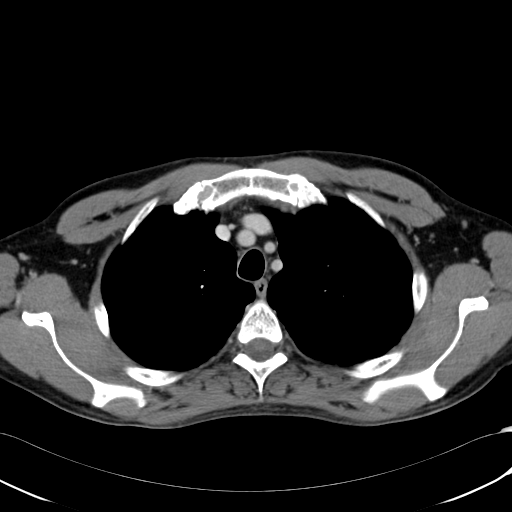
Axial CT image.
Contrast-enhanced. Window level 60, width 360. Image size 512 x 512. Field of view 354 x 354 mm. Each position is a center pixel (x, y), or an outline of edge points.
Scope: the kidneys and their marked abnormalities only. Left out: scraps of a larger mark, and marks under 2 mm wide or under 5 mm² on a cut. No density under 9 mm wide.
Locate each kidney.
No kidney is on this slice, which lies roughly 25 cm above the level of the kidneys.
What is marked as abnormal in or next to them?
None.